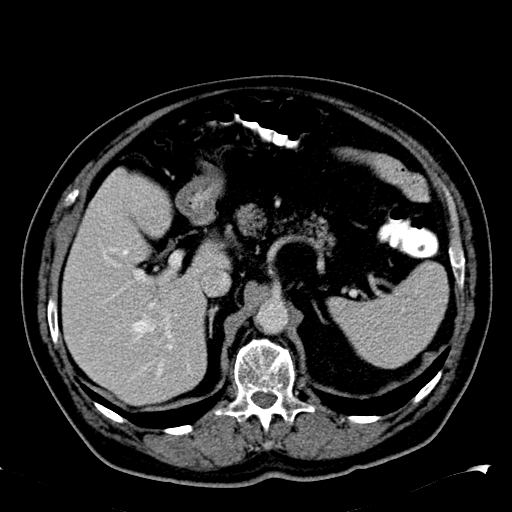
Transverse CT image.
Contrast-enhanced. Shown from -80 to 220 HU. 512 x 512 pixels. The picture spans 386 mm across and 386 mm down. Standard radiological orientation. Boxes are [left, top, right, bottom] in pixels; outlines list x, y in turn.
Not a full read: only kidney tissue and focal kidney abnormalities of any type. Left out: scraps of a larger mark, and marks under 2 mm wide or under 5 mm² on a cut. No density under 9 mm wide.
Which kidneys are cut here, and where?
The slice lies above the level of the kidney, by less than 3 cm; no kidney tissue is cut.
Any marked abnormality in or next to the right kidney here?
No.
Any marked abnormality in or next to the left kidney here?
No.